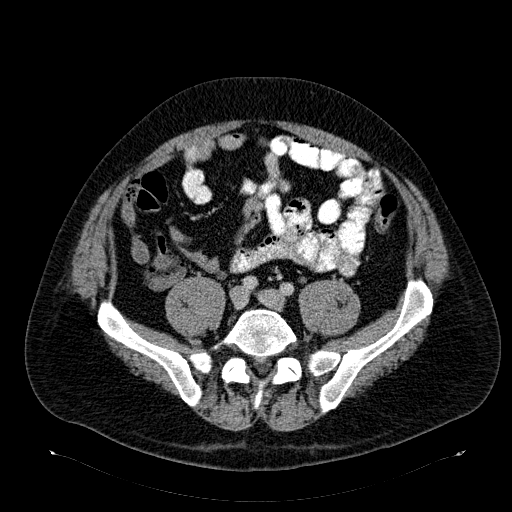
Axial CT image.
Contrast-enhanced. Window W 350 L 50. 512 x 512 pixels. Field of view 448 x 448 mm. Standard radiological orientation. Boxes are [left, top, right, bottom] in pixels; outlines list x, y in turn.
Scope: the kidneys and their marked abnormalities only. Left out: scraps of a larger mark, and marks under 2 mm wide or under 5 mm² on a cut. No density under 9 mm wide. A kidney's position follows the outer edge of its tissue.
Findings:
This slice is roughly 7 cm below the level of the kidneys and shows no kidney.